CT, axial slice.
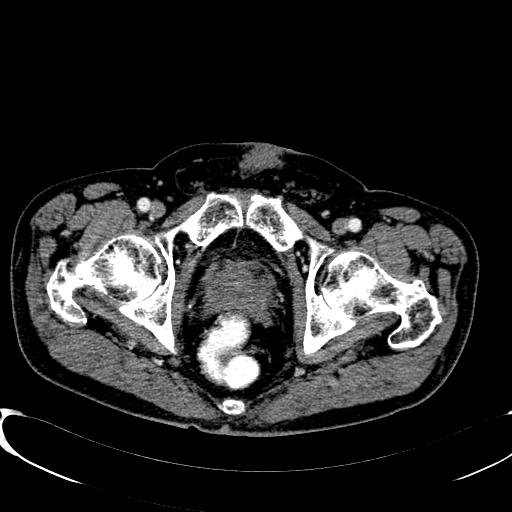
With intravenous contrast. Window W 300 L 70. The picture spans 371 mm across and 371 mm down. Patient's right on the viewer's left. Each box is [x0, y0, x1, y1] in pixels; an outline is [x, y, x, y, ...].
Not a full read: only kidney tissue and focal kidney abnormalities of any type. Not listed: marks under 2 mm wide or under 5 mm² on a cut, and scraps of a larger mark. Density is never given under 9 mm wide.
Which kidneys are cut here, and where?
The slice lies below the level of the kidneys, by roughly 19 cm; no kidney tissue is cut.
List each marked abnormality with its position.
None.